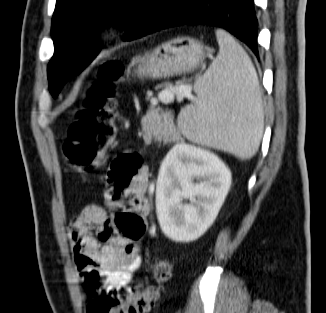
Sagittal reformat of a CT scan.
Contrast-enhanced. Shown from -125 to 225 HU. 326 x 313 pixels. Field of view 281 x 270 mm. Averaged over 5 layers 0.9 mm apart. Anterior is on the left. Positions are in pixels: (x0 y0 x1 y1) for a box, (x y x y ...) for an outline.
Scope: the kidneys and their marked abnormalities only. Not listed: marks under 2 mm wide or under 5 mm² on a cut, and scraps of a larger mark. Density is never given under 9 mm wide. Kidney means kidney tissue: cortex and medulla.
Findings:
Left kidney tissue: outline (181 143 199 147 221 159 228 166 231 173 230 190 225 198 221 209 218 212 214 223 200 238 194 242 188 243 173 242 164 234 160 228 156 211 157 178 160 166 164 158 174 145).
The left kidney shows no marked focal lesion here.